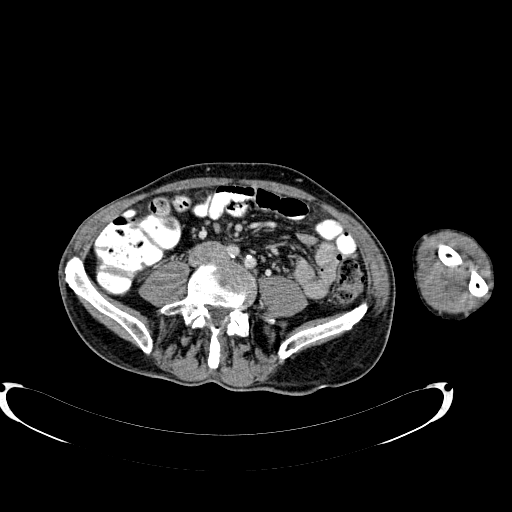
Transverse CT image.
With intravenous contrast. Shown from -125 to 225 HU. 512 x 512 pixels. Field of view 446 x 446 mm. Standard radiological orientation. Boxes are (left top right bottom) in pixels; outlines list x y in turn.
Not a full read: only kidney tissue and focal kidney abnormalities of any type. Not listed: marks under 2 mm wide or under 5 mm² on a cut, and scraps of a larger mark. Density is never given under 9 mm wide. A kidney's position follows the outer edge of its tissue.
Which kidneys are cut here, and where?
This slice is roughly 3 cm below the level of the kidneys and shows no kidney.
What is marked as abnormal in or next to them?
None.